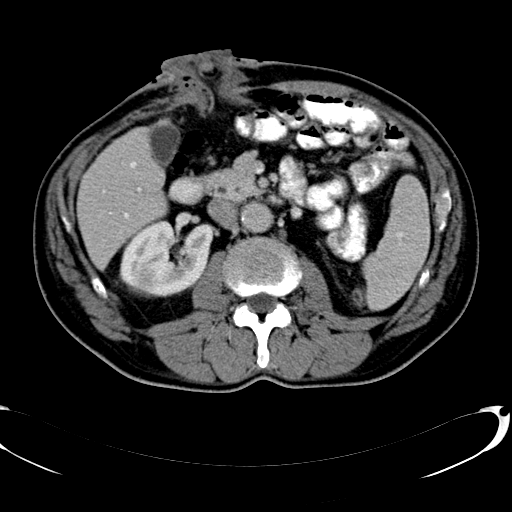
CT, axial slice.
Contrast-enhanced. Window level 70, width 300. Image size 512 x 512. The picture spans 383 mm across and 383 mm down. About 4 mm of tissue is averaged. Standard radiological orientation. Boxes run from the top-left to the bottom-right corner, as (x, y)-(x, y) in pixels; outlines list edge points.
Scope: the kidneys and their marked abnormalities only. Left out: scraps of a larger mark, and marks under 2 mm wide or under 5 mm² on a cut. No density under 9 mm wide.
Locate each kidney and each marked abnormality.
Right kidney (118, 220)-(216, 300). The left kidney is not seen on this cut.
[{"finding": "focal lesion", "kidney": "right", "notes": "only its edge is cut here", "location": "(128, 286)-(147, 296)"}]